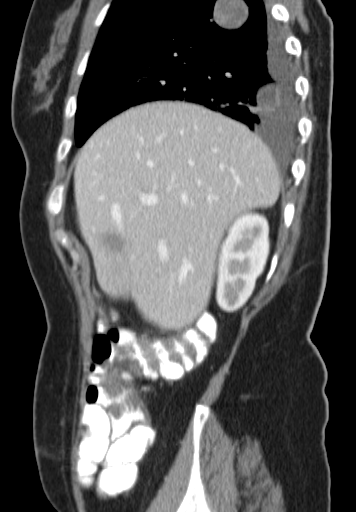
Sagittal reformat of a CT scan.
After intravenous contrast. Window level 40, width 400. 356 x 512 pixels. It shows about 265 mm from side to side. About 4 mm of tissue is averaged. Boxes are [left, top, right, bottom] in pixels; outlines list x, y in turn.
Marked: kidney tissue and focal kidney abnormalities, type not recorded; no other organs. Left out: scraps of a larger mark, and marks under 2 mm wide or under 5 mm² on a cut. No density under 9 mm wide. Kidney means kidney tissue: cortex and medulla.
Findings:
Right kidney [215, 212, 271, 314].
No abnormality is recorded in the right kidney on this cut.